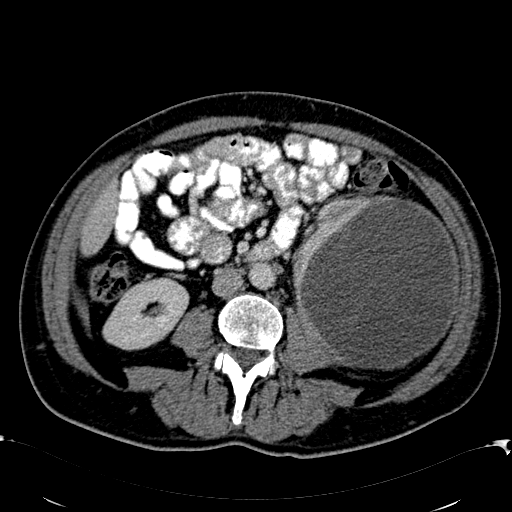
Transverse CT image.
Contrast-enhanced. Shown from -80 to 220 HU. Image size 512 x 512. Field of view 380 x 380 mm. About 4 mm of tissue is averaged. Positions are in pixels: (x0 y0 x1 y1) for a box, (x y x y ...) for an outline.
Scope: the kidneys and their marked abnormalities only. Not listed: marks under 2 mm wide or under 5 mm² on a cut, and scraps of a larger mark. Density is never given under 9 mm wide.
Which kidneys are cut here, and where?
The right renal parenchyma is at (102 278 192 350), at the level of its lower third. Left kidney tissue: outline (372 195 374 197 370 199 360 209 357 215 331 233 318 249 310 256 307 264 306 274 303 279 302 304 306 317 322 336 326 344 331 347 344 360 352 366 347 367 336 364 322 357 310 343 305 333 299 309 294 296 292 288 292 278 293 271 296 266 297 255 301 244 309 227 319 213 325 207 333 203 350 201).
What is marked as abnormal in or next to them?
The left kidney has a focal abnormality of 130 by 115 mm, outline (374 196 400 197 426 209 438 219 446 229 453 243 458 262 458 300 455 306 453 317 450 319 443 338 434 349 411 364 392 370 364 369 348 364 330 347 326 345 322 337 306 318 302 305 303 278 306 273 307 263 310 255 318 248 330 233 356 215 360 208); average density 15 HU, close to water in density.
The right kidney shows no marked focal abnormality here.